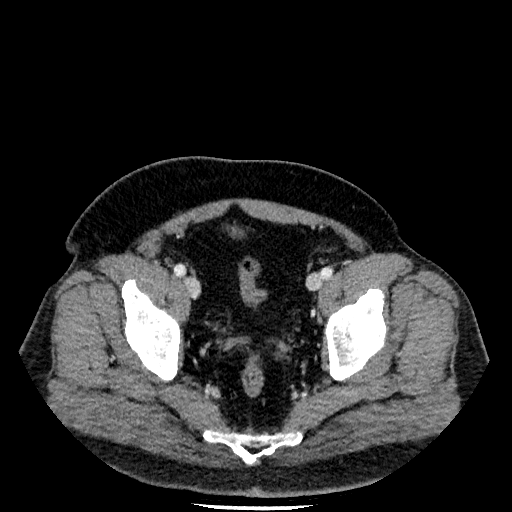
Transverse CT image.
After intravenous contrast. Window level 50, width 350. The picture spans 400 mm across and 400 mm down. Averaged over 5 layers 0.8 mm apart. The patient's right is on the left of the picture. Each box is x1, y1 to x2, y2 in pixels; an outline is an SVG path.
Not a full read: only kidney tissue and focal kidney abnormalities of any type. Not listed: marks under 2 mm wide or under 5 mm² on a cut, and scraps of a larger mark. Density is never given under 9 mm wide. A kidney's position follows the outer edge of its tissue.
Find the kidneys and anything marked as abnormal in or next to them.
No kidney is on this slice, which lies roughly 12 cm below the level of the kidney.